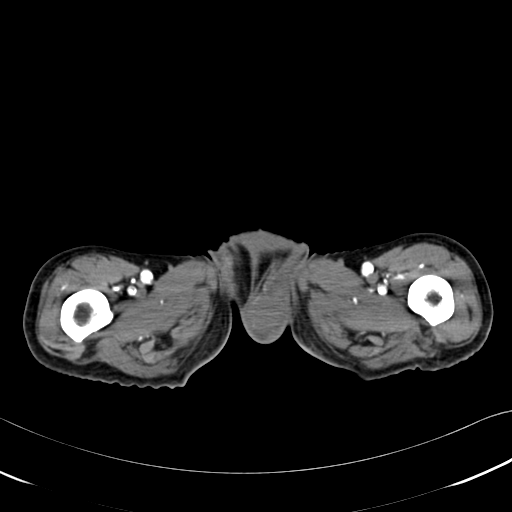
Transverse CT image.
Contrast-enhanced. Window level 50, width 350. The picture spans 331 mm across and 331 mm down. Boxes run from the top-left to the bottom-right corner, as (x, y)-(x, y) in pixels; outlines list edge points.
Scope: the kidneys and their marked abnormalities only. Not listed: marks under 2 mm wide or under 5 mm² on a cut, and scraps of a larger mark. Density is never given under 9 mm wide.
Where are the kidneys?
This slice is roughly 27 cm below the level of the kidneys and shows no kidney.
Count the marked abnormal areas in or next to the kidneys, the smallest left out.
None.